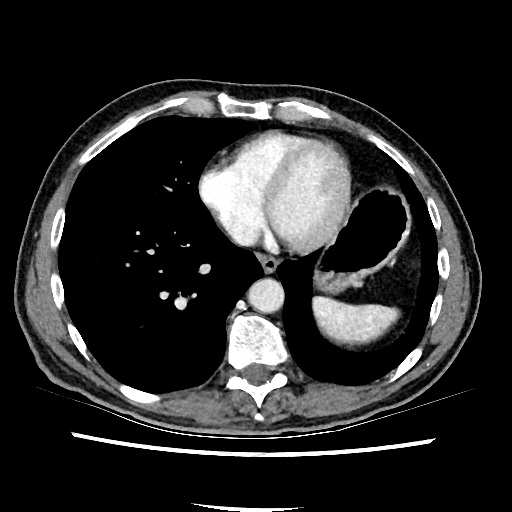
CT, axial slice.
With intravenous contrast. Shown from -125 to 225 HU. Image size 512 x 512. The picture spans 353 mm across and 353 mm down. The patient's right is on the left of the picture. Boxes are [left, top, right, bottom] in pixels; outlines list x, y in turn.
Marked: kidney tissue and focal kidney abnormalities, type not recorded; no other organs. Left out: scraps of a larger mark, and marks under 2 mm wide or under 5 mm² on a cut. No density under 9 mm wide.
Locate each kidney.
This slice is about 6 cm above the level of the kidneys and shows no kidney.
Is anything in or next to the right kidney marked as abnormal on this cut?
No.
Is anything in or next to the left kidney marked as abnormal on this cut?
No.